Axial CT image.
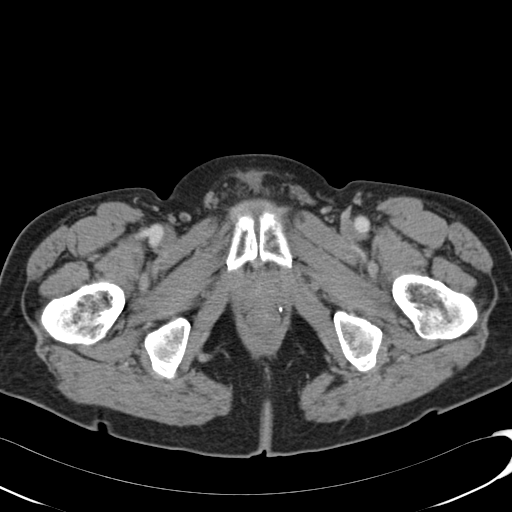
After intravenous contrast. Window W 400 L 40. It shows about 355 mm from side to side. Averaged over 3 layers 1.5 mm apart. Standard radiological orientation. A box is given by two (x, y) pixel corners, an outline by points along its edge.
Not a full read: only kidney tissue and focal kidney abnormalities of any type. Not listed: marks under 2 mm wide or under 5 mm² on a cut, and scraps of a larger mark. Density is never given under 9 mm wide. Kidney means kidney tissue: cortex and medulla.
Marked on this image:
This slice is roughly 20 cm below the level of the kidneys and shows no kidney.